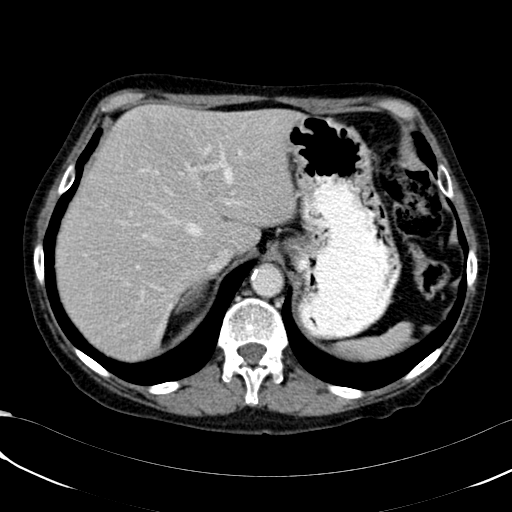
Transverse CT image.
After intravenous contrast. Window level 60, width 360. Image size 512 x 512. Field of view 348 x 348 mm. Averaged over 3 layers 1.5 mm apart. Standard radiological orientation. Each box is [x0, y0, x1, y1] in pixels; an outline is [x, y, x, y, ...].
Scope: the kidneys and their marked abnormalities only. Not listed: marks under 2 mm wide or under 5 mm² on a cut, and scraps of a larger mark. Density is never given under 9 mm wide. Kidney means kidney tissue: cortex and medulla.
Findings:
This slice is less than 3 cm above the level of the kidneys and shows no kidney.